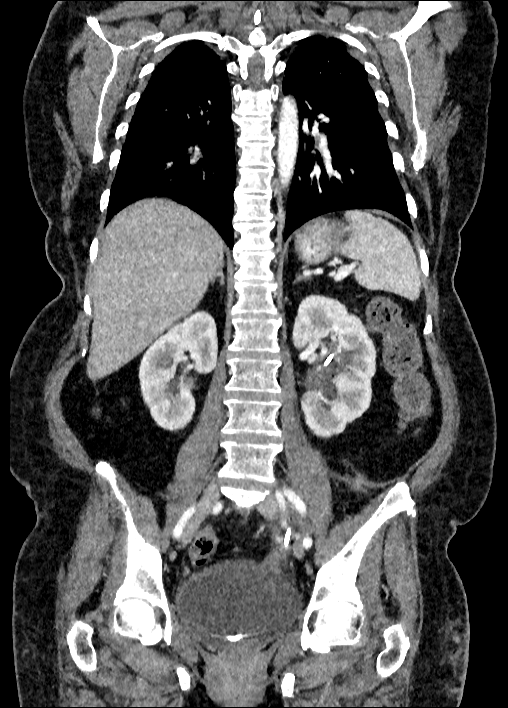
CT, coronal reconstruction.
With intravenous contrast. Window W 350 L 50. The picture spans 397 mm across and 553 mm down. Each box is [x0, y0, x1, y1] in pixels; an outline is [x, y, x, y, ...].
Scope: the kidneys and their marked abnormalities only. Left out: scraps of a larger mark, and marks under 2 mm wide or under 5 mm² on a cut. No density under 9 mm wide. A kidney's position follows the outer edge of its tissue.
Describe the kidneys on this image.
Right kidney tissue: [137, 309, 220, 432]. Left kidney [290, 292, 378, 439].
No focal abnormality is marked in either kidney on this image.